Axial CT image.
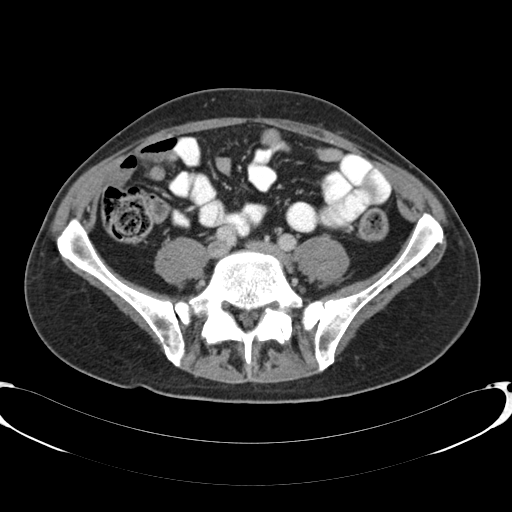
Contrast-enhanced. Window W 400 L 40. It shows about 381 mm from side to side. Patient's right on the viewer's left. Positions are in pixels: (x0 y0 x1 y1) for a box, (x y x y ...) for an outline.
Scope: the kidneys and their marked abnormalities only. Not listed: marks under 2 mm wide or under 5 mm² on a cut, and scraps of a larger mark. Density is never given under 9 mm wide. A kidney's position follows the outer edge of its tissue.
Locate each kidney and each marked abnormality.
No kidney is on this slice, which lies roughly 6 cm below the level of the kidneys.